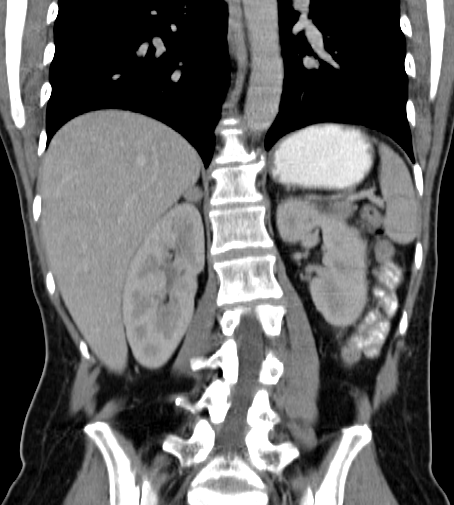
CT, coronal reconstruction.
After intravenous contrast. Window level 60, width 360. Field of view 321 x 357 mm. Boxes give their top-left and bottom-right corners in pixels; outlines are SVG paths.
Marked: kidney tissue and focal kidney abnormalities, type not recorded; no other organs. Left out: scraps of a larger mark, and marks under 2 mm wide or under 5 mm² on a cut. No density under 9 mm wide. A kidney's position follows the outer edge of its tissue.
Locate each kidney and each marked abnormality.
Right kidney tissue: x1=122 y1=201 x2=207 y2=371. The left renal parenchyma is at x1=274 y1=198 x2=370 y2=330.
No lesion is recorded in either kidney on this cut.